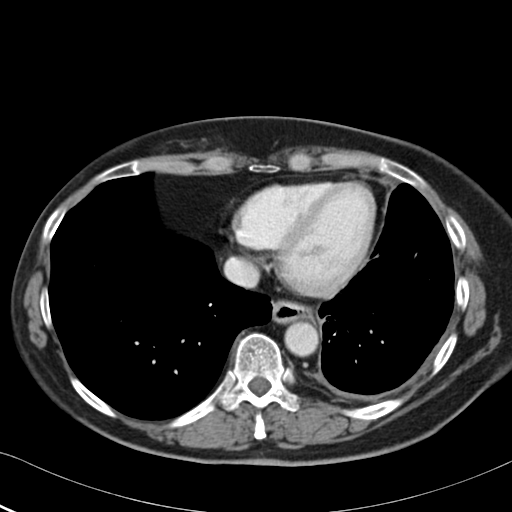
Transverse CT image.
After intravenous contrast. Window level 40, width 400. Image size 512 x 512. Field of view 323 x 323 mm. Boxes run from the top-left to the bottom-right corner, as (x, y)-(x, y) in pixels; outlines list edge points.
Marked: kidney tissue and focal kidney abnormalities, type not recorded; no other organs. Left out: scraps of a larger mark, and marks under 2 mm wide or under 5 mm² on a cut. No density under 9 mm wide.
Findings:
The slice lies above the level of the kidneys, by about 7 cm; no kidney tissue is cut.